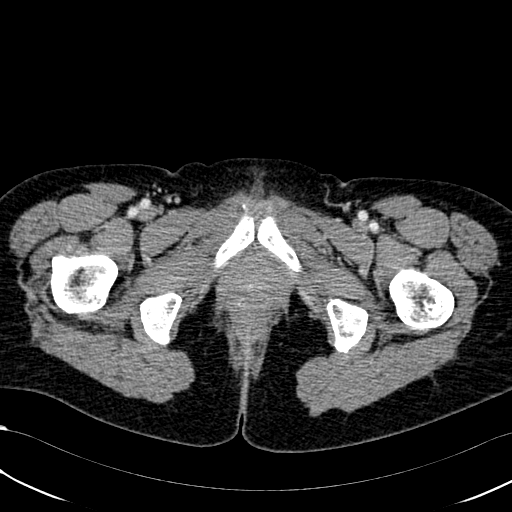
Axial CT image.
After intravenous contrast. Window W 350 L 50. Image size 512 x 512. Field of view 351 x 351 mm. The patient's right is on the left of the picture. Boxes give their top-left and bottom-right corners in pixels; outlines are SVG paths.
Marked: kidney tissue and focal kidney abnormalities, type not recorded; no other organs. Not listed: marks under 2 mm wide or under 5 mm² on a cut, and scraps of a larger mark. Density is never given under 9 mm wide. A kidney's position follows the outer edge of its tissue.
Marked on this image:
No kidney is on this slice, which lies about 21 cm below the level of the kidneys.